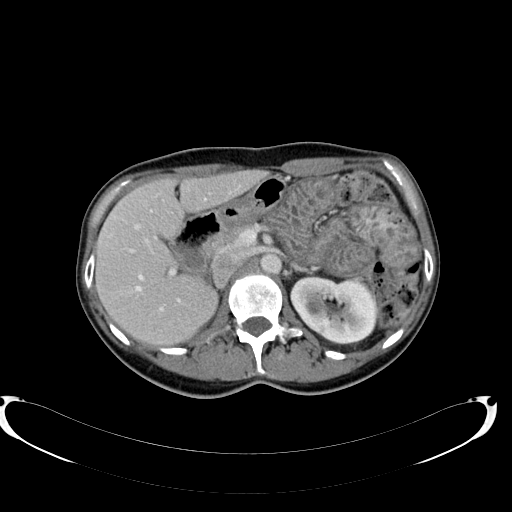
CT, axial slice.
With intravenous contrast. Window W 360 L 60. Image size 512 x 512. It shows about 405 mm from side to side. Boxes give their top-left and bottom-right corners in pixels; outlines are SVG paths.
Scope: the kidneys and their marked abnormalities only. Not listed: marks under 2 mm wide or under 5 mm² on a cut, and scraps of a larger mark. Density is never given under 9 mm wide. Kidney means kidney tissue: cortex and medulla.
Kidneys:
The right kidney is absent. The left renal parenchyma is at x1=289 y1=275 x2=378 y2=345.
The left kidney has a focal lesion of 10 x 8 mm, medial part, at x1=305 y1=302 x2=318 y2=315.